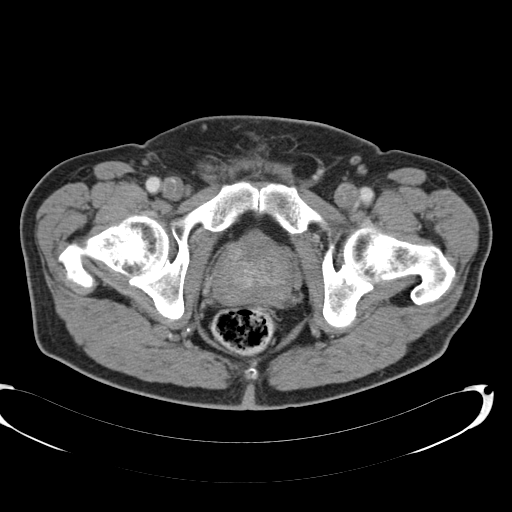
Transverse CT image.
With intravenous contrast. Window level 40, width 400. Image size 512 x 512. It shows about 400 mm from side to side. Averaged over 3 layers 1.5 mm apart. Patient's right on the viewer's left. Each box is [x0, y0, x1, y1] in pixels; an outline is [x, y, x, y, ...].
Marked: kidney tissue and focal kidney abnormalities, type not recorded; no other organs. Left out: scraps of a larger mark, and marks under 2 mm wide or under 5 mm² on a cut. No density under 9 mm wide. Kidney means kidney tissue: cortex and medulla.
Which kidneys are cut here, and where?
This slice is roughly 18 cm below the level of the kidney and shows no kidney.
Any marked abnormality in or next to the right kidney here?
No.
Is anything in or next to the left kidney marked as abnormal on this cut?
No.